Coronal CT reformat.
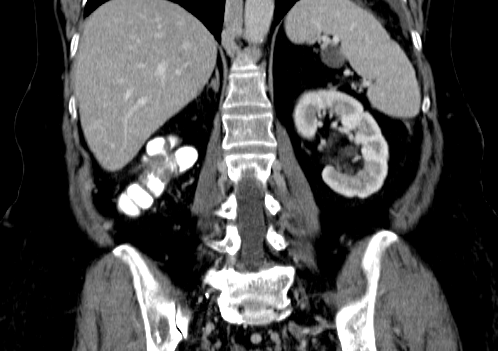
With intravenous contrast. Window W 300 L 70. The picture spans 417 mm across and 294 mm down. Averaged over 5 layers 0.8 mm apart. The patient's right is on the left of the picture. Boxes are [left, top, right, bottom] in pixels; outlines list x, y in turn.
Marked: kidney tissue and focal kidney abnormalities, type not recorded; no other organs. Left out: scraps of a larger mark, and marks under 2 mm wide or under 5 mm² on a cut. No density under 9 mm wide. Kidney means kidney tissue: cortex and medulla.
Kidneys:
The right renal fossa holds no kidney. Left kidney tissue: outline [320, 89, 334, 89, 342, 91, 347, 95, 351, 95, 357, 99, 361, 103, 363, 108, 374, 118, 380, 127, 383, 137, 387, 142, 387, 176, 379, 191, 377, 191, 373, 195, 370, 195, 366, 199, 359, 199, 357, 195, 351, 199, 342, 195, 339, 195, 326, 184, 322, 177, 322, 172, 326, 165, 332, 165, 343, 172, 350, 174, 355, 174, 363, 168, 364, 160, 362, 155, 362, 148, 360, 145, 356, 144, 355, 132, 343, 125, 336, 116, 329, 111, 326, 112, 322, 118, 318, 119, 317, 131, 311, 140, 303, 138, 296, 130, 294, 122, 294, 110, 297, 102, 304, 93].
Marked area at the sinus of the left kidney, at [324, 130, 341, 149]; as with every area marked in the sinus, lesion and collecting system are not told apart; average density -15 HU. Area marked in the left renal sinus, outline [344, 145, 354, 145, 352, 148, 354, 151, 354, 155, 348, 159, 338, 160, 337, 161, 342, 166, 335, 166, 333, 163, 327, 163, 326, 162, 329, 156, 336, 156, 338, 154, 336, 152, 330, 152, 339, 149]; average density 0 HU, hypodense to the adjacent parenchyma (95 HU).